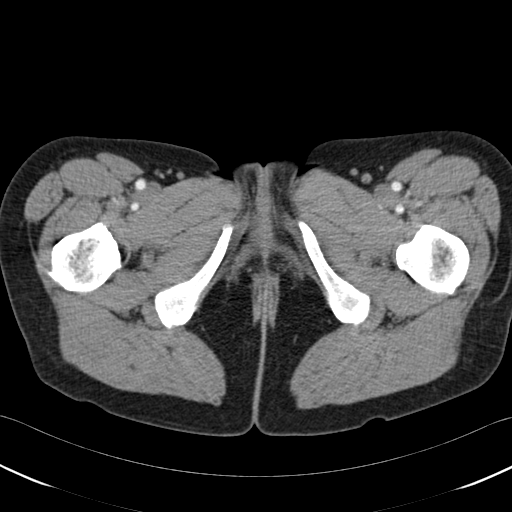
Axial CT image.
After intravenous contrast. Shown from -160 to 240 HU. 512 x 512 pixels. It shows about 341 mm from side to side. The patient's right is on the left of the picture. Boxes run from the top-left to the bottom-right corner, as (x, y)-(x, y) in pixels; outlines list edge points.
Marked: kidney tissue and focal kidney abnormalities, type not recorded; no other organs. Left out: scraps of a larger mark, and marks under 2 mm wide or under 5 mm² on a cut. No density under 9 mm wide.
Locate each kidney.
No kidney is on this slice, which lies roughly 24 cm below the level of the kidneys.
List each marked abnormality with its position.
None.